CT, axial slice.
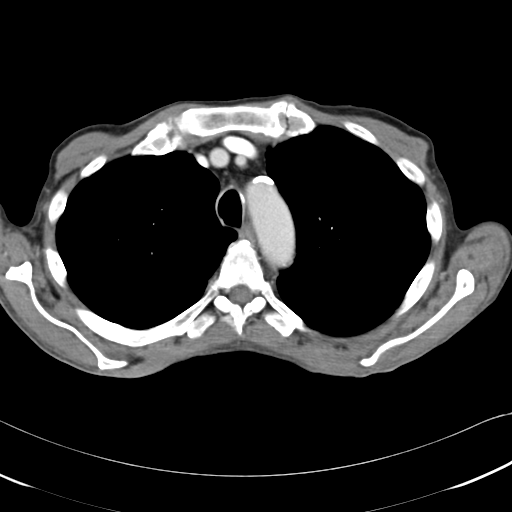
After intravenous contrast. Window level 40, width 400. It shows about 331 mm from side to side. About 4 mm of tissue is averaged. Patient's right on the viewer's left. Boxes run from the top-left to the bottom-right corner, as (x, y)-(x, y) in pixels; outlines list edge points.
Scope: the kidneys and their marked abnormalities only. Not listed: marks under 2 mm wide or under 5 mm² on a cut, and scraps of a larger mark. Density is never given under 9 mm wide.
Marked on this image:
No kidney is on this slice, which lies roughly 18 cm above the level of the kidneys.